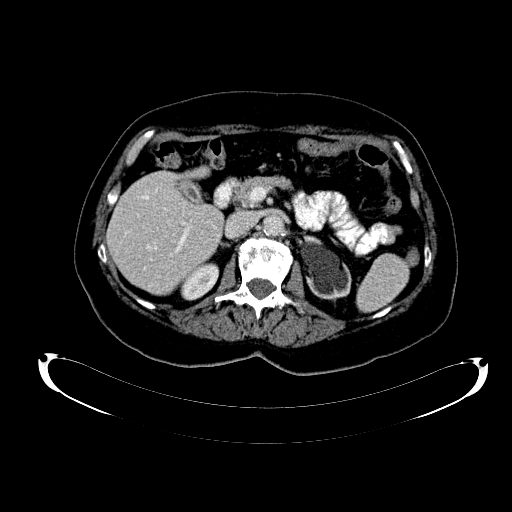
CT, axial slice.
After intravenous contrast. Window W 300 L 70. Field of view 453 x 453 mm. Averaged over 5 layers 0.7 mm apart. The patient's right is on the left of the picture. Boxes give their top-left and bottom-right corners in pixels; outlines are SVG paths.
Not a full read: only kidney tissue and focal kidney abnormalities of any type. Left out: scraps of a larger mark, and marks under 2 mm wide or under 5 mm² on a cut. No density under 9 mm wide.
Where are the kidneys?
Right kidney tissue: x1=178 y1=261 x2=221 y2=303; the slice crosses its upper third. Left kidney x1=304 y1=262 x2=353 y2=302, at the level of its middle third.
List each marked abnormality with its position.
No abnormality is recorded in either kidney on this cut.